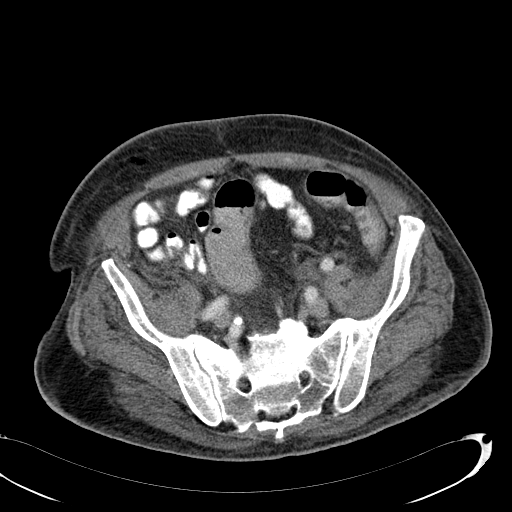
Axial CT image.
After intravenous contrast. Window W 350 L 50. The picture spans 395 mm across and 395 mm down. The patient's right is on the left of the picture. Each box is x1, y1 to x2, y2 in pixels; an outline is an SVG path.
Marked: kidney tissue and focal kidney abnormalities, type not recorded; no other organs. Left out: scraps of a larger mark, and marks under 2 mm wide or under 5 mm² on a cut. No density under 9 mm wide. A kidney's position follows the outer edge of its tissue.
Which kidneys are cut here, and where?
No kidney is on this slice, which lies about 5 cm below the level of the kidneys.
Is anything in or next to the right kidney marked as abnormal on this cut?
No.
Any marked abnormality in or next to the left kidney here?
No.